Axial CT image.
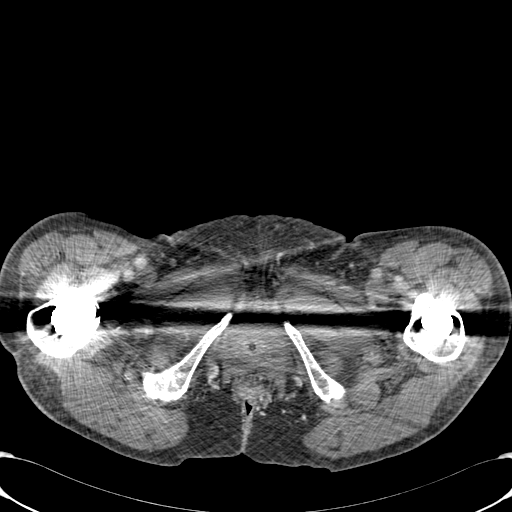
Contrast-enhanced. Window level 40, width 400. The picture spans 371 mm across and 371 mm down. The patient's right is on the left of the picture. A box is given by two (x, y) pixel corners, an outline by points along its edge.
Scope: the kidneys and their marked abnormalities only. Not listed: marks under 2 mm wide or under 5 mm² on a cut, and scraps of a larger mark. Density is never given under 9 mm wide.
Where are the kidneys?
No kidney is on this slice, which lies about 21 cm below the level of the kidneys.
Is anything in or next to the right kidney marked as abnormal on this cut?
No.
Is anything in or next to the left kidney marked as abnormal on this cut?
No.